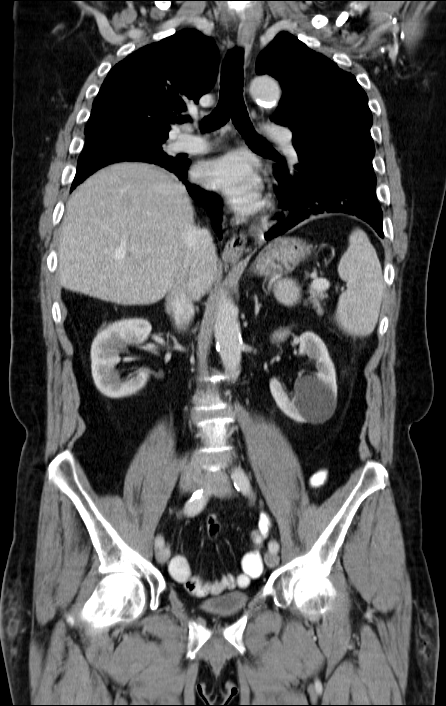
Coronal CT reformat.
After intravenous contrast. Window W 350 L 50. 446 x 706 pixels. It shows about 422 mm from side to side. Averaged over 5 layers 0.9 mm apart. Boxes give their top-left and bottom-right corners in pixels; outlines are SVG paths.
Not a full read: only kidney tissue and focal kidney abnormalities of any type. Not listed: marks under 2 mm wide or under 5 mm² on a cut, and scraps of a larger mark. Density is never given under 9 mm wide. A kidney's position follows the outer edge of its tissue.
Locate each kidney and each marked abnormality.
Right kidney tissue: outline M129 318H142L148 320L151 325V331L149 336L142 343L130 345L122 349L115 368L124 380L135 375L139 371L147 372V381L145 385L133 395L118 398L109 397L99 390L93 377L91 358L92 344L102 328L116 321Z. Left kidney tissue: in three parts, outline M272 378H276L283 385L290 397L294 395L293 404L298 413L305 420L304 422L295 421L285 414L276 404L272 396L270 387V382Z, outline M281 330L289 331L288 336L285 340H283L281 342L278 343L274 342L272 340L273 334L275 331H280Z and outline M305 331H312L315 334H317L322 339L327 348L336 372L338 388L337 398L333 388L326 382L316 377L318 371L314 361L305 354L301 353L300 351L299 338Z.
4.9 x 4.1 cm focal lesion of the left kidney, lateral lower third, outline M303 375H313L321 380H324L333 387L337 405L333 415L323 424L308 423L298 414L293 405L294 385L296 381Z; mean about 10 HU, near water density, darker than the nearby kidney tissue (about 110 HU).
No focal lesion is recorded in the right kidney on this cut.